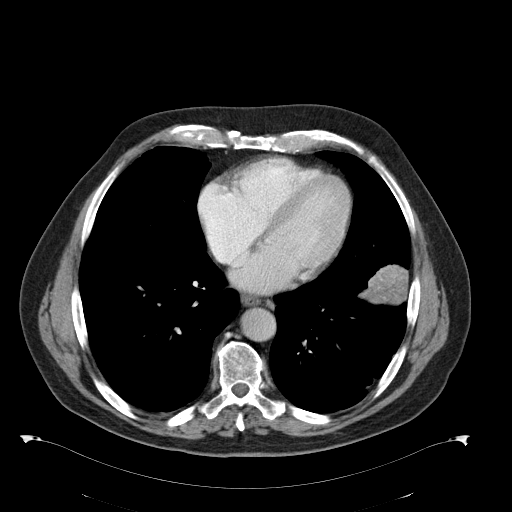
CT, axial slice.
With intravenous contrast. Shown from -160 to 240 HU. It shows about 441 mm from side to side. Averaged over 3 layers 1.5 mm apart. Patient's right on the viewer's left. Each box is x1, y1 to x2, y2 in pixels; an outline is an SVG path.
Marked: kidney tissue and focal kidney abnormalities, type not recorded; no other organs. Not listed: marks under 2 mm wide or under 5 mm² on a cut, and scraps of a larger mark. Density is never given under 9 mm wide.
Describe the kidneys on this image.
The slice lies above the level of the kidneys, by about 7 cm; no kidney tissue is cut.